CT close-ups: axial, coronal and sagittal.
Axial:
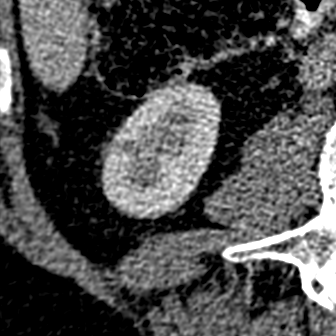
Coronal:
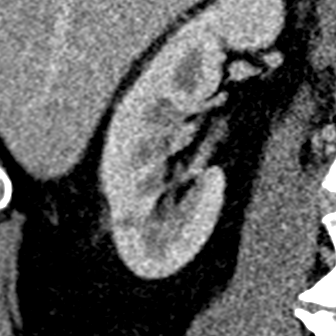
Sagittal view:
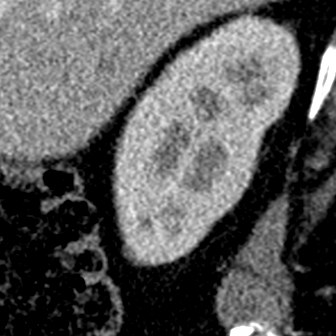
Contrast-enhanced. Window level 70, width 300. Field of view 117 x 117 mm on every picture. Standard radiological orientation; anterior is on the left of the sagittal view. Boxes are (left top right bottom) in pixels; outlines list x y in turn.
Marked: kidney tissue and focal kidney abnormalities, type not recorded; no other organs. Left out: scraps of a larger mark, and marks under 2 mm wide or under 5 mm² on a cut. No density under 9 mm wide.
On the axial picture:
Right kidney (99 80 223 220); the slice crosses its lower third.
Focal lesion of the right kidney, lateral part, 6 mm, at (116 135 138 153).
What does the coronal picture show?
The right renal parenchyma is at (96 0 287 284).
Focal lesion of the right kidney, lateral lower third, at (116 218 137 230).
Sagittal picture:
Right kidney (110 17 303 266).
Focal lesion of the right kidney, at (136 218 154 230); smaller than 5 mm in this plane.
The focal lesion at (116 135 138 153) (axial), (116 218 137 230) (coronal) and (136 218 154 230) (sagittal) is one and the same: right kidney, lateral lower third, 6 mm on the axial cut.